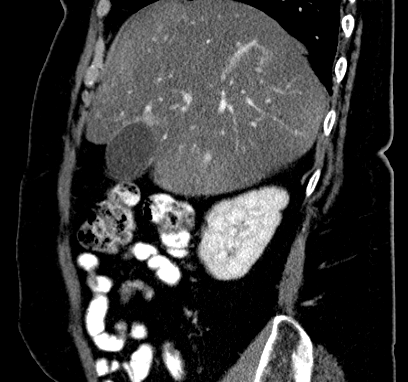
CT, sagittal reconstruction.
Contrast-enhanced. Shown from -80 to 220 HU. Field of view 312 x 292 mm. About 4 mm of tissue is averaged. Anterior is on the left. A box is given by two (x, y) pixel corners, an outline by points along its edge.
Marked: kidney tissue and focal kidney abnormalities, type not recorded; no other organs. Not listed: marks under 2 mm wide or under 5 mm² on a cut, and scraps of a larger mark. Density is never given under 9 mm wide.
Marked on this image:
Right kidney (197, 186)-(290, 282).
No focal lesion is recorded in the right kidney on this cut.